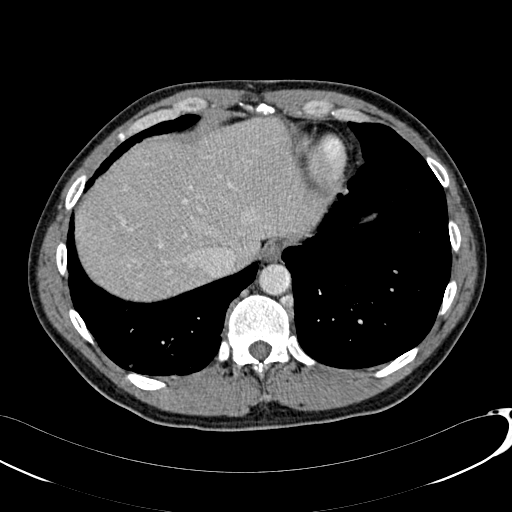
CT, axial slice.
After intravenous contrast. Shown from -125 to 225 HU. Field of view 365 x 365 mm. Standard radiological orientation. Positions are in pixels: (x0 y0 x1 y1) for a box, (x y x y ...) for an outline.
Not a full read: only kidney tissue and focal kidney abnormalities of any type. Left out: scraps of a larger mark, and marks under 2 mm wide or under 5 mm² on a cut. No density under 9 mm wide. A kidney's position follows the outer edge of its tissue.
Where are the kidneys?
The slice lies above the level of the kidneys, by roughly 5 cm; no kidney tissue is cut.
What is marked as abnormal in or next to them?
None.